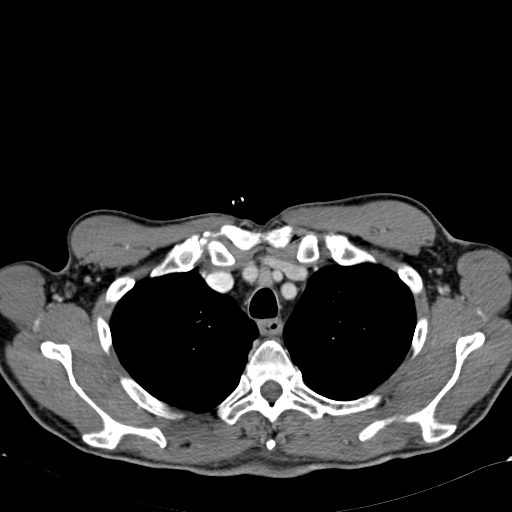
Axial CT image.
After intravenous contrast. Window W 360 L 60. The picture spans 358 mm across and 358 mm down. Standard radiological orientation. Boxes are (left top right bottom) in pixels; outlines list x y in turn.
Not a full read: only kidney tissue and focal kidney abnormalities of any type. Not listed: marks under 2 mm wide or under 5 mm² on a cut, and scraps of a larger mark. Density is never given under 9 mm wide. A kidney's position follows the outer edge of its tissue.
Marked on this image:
No kidney is on this slice, which lies about 23 cm above the level of the kidney.